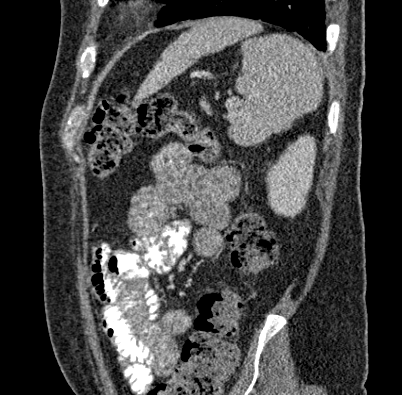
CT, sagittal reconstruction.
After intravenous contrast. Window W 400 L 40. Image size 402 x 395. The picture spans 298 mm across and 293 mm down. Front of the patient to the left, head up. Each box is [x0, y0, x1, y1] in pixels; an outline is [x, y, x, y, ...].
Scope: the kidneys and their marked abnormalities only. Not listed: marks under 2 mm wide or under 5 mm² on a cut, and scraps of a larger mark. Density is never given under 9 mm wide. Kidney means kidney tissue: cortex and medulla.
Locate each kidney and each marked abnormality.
Left kidney tissue: outline [296, 140, 312, 140, 317, 145, 317, 154, 314, 158, 313, 178, 308, 188, 305, 204, 302, 206, 302, 212, 297, 217, 283, 218, 278, 215, 276, 212, 276, 208, 271, 202, 271, 195, 269, 193, 269, 186, 267, 184, 266, 176, 271, 173, 271, 171, 280, 161, 286, 148].
The left kidney shows no marked lesion here.